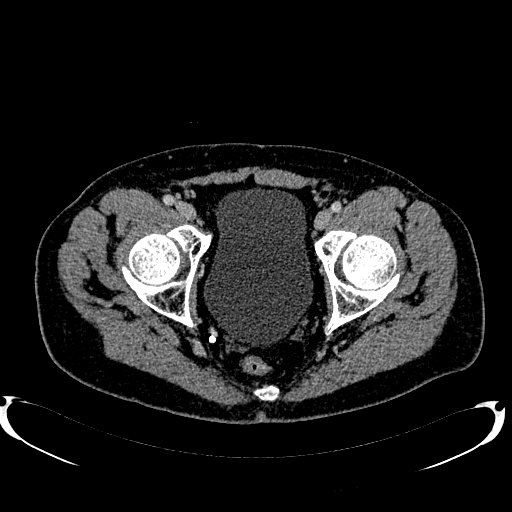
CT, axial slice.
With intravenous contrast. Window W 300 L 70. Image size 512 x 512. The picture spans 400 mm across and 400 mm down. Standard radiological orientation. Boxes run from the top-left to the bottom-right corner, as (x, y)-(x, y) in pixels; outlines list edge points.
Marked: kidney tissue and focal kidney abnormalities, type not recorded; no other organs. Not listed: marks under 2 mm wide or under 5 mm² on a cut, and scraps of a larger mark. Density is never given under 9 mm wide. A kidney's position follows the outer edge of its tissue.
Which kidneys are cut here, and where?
No kidney is on this slice, which lies roughly 15 cm below the level of the kidneys.
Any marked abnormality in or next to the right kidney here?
No.
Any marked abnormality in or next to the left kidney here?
No.